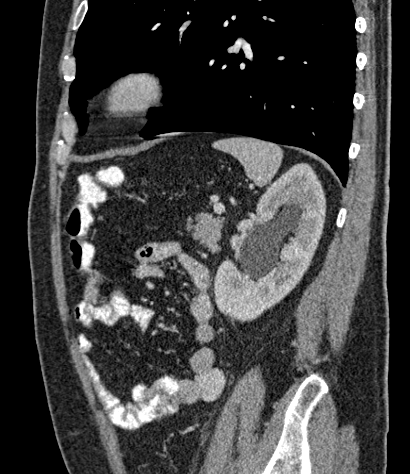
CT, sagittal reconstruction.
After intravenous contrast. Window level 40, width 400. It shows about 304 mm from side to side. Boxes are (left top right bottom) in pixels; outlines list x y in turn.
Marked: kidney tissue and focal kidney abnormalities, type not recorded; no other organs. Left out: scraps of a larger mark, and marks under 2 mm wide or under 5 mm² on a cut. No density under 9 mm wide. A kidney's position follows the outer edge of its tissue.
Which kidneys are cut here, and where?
Left kidney tissue: (213 161 328 323).
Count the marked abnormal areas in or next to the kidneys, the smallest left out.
None.
No abnormality is recorded in the left kidney on this cut.